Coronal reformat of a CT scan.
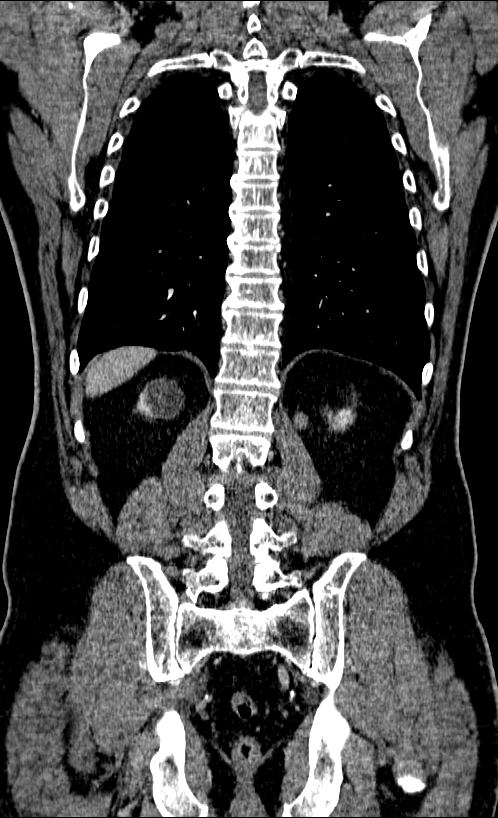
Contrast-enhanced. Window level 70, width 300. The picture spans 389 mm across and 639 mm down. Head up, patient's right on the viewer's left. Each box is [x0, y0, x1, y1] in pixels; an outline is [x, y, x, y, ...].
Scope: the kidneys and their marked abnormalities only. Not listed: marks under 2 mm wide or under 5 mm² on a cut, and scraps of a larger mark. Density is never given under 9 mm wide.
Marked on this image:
Right kidney tissue: outline [142, 394, 145, 395, 146, 403, 152, 414, 158, 414, 160, 416, 172, 416, 173, 418, 172, 419, 147, 419, 145, 417, 143, 417, 139, 403, 139, 399]. The left renal parenchyma is at [328, 407, 355, 432].
Focal lesion of the right kidney, 33 x 31 mm, outline [155, 378, 174, 378, 185, 394, 183, 407, 174, 417, 160, 417, 158, 415, 152, 415, 146, 405, 146, 400, 144, 396, 146, 386]; about 10 HU inside, darker than the nearby kidney tissue (about 80 HU).
Focal lesion of the left kidney, at [293, 410, 309, 429]; seen only at its margin on this cut.